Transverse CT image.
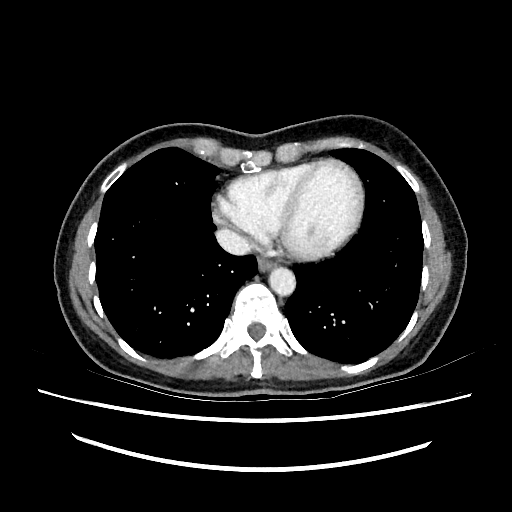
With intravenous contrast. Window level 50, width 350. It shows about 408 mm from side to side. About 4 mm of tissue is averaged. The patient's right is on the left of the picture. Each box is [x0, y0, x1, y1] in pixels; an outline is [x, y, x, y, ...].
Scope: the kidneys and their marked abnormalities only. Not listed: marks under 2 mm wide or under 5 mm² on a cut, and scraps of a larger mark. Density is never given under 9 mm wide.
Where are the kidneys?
This slice is roughly 5 cm above the level of the kidneys and shows no kidney.
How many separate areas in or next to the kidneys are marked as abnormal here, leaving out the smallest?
None.